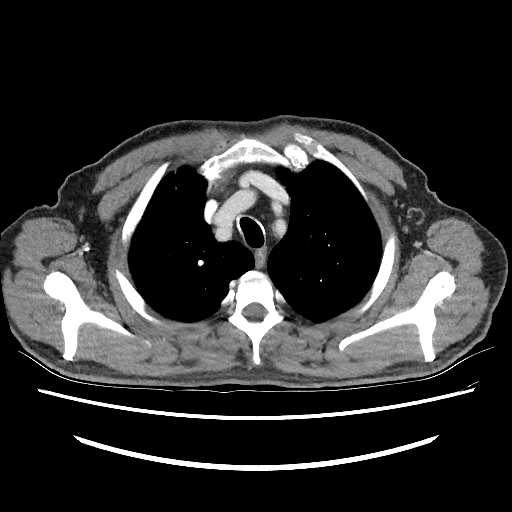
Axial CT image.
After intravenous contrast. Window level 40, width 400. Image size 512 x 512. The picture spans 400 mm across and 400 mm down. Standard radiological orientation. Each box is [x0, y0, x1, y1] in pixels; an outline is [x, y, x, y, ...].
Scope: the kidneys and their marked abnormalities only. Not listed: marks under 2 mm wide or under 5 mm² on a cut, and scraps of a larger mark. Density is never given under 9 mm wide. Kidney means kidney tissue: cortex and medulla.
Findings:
This slice is about 20 cm above the level of the kidneys and shows no kidney.